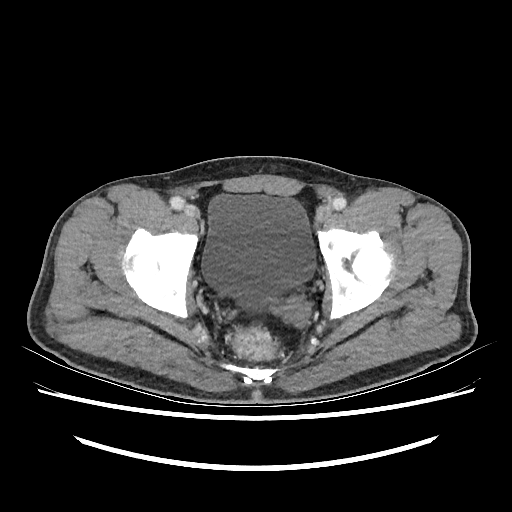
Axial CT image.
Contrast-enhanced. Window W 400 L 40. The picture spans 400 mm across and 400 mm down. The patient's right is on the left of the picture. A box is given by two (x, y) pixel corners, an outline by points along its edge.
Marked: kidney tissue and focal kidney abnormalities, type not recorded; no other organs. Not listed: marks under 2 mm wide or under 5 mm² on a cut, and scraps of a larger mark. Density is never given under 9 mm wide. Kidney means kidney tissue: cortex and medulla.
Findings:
The slice lies below the level of the kidneys, by about 15 cm; no kidney tissue is cut.